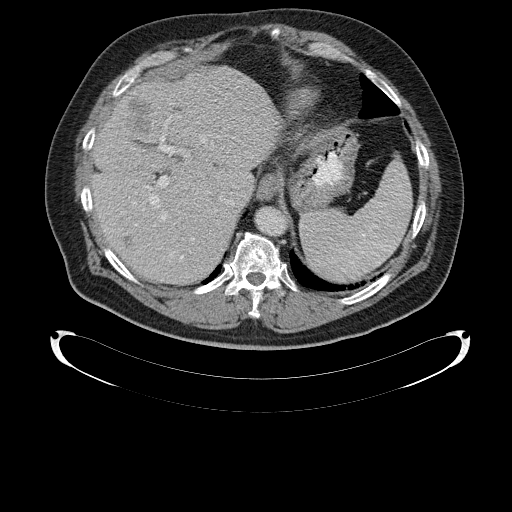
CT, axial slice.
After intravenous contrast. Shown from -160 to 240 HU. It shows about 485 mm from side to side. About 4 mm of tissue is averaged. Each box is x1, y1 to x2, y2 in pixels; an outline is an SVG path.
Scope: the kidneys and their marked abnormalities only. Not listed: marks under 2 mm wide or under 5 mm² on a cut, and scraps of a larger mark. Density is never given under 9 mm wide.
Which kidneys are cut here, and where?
The slice lies above the level of the kidneys, by about 4 cm; no kidney tissue is cut.
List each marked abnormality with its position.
None.